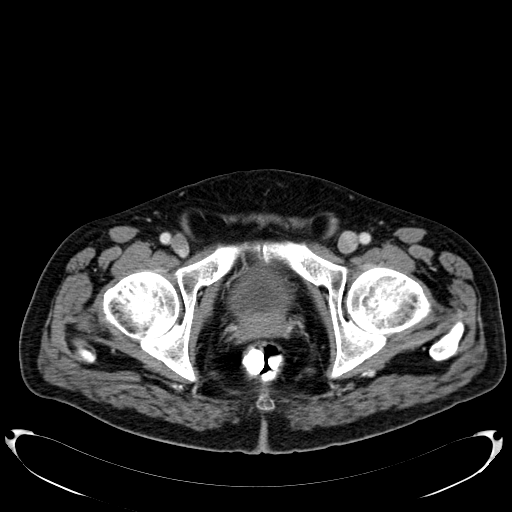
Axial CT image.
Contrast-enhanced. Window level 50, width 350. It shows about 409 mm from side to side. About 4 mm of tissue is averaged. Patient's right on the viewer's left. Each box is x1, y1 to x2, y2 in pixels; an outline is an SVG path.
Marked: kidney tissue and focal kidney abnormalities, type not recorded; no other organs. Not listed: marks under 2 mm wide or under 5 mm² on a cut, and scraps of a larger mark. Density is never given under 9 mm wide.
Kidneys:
This slice is roughly 19 cm below the level of the kidneys and shows no kidney.